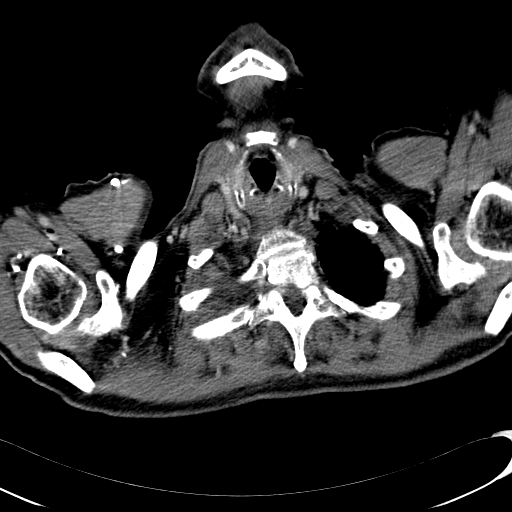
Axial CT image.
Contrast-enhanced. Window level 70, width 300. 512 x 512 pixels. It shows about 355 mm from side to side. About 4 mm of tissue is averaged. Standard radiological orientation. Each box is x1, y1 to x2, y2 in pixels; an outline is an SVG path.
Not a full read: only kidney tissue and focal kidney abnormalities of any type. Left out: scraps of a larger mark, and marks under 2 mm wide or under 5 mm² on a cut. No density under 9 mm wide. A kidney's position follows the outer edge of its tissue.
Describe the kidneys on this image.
No kidney is on this slice, which lies about 25 cm above the level of the kidneys.